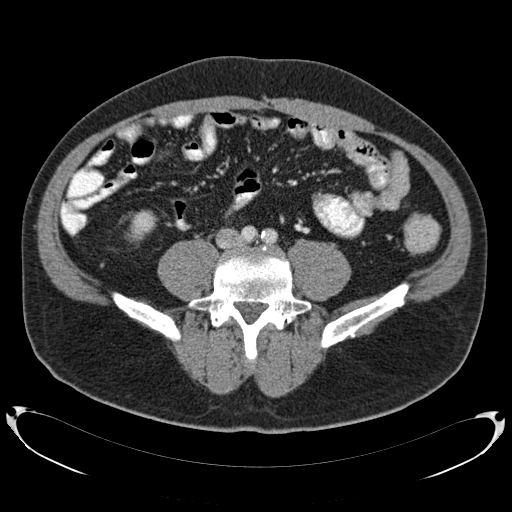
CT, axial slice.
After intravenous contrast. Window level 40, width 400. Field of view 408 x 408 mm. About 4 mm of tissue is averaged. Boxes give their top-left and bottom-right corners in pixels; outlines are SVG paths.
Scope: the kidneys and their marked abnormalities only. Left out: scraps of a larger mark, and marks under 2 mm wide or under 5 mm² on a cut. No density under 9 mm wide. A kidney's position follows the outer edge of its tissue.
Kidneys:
Right kidney tissue: x1=127 y1=208 x2=159 y2=243, cut through its lower pole. No left kidney on this image.
No focal lesion is recorded in the right kidney on this cut.